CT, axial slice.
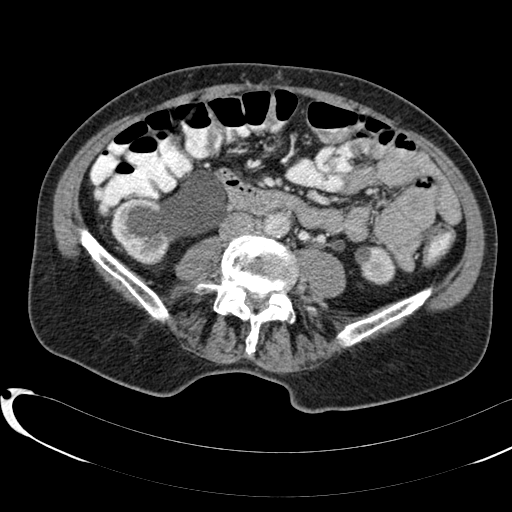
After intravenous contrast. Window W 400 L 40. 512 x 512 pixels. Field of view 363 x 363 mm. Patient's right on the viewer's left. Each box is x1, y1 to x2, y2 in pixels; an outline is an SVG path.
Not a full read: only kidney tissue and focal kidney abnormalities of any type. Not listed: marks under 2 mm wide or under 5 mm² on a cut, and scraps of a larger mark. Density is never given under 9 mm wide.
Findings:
Right kidney tissue: outline M134 199L153 201V203H156L160 206V210L158 212L145 208L137 209L130 214L127 220V228L133 234H143L148 237H151L148 244V247L151 249L157 245L160 237H166V254L156 263H142L136 261L113 236L112 224L114 212L116 214L120 206L127 203H125L126 201Z. Left kidney tissue: outline M369 246L382 248L383 250L386 251V253L391 257L392 261L394 262L395 276L394 279L388 285L372 284L371 282H368L361 274L360 264L362 262L368 261L372 253Z, at the level of its lower third.
[{"finding": "abnormality", "kidney": "left", "site": "anteromedial part", "size": "13 x 11 mm", "density": "attenuation near 20 HU, near water density", "location": "x1=353 y1=246 x2=373 y2=265"}]
The right kidney shows no marked abnormality here.